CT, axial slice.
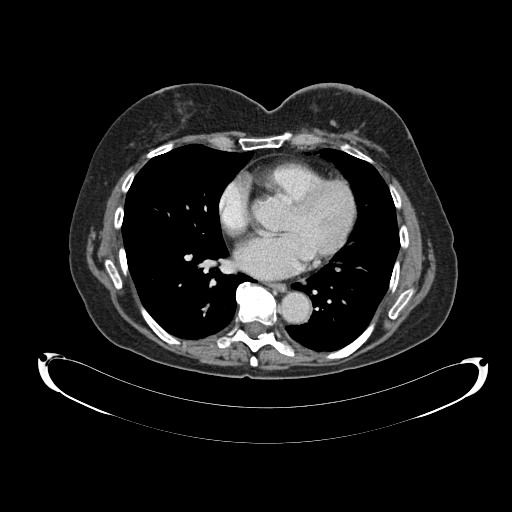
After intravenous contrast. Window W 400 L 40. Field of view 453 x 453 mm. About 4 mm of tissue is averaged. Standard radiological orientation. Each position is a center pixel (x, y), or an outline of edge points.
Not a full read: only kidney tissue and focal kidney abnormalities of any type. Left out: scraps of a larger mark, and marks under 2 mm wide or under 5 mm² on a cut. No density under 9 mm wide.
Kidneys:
The slice lies above the level of the kidneys, by roughly 11 cm; no kidney tissue is cut.